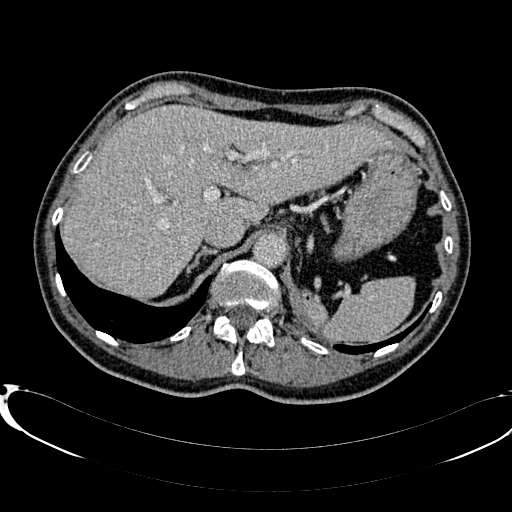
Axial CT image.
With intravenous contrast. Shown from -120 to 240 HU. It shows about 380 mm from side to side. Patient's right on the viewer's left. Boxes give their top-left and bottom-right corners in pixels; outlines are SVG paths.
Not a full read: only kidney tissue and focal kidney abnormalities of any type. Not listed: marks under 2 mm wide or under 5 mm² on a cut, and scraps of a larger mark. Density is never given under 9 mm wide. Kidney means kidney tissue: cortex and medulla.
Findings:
This slice is about 4 cm above the level of the kidney and shows no kidney.